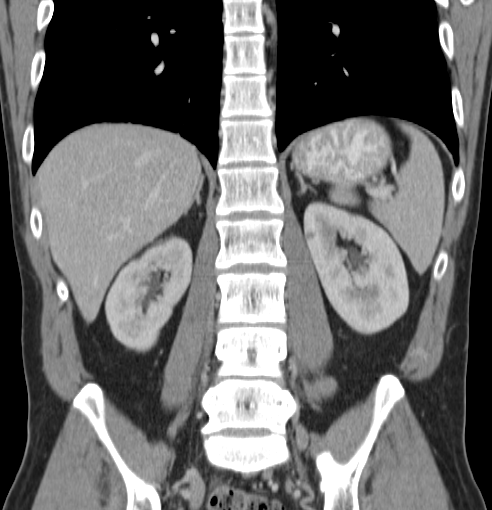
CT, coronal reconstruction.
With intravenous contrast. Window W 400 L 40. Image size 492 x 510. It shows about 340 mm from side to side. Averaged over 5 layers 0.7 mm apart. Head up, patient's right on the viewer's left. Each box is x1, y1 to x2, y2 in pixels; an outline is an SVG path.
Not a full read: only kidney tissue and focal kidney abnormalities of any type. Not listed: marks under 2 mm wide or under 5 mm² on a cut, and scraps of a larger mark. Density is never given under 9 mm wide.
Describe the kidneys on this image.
Right kidney tissue: outline M172 238L184 240L190 247L192 254V271L190 282L183 295L174 306L167 322L159 331L152 347L150 349L144 350L129 347L121 343L111 330L109 320L106 316V302L109 293L124 267L130 262L142 256L152 247Z. Left kidney tissue: outline M311 204H326L349 213L353 216L364 217L383 230H385L386 233L390 235L398 247L403 260L406 277L408 280L409 302L406 310L388 326L375 332H358L344 320L333 308L326 295V292L313 263L308 248L307 239L311 236L305 232V213L307 208Z.
- Left renal abnormality, at x1=305 y1=233 x2=313 y2=240; under 5 mm on this cut.
The right kidney shows no marked abnormality here.